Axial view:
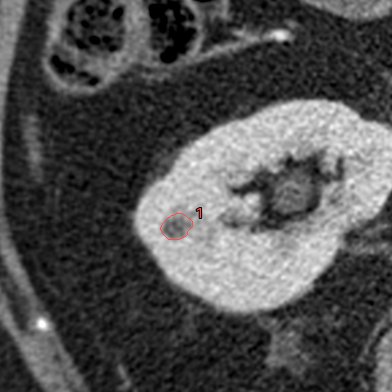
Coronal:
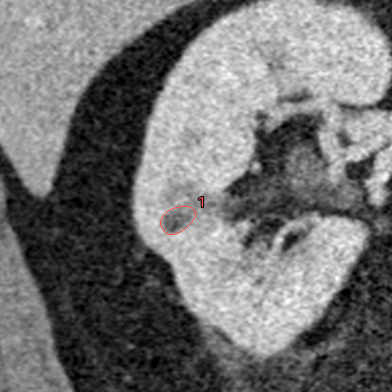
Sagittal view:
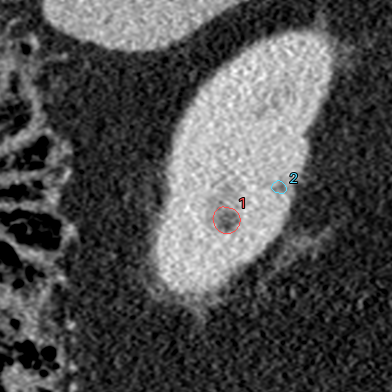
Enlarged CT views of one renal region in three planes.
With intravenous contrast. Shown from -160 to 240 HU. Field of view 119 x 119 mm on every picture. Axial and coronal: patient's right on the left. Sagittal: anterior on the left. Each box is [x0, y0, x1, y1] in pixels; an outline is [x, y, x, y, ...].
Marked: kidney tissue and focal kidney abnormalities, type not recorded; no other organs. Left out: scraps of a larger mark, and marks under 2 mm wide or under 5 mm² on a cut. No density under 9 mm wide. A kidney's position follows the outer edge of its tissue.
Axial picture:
Right kidney [131, 96, 391, 316].
1. 9 x 7 mm focal lesion of the right kidney, lateral part.
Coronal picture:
Right kidney tissue: [130, 0, 391, 356].
1. The right kidney has a focal lesion of 10 x 7 mm, lateral part.
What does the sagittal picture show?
Right kidney tissue: [155, 28, 335, 290].
1. 8 x 7 mm focal lesion of the right kidney.
2. Focal lesion of the right kidney, under 5 mm on this cut.
Axial [160, 213, 193, 240], coronal [160, 206, 196, 235] and sagittal [212, 206, 241, 234] show the same focal lesion: right kidney, lateral part, at the junction of the lower third and middle third, 10 x 8 x 8 mm (transverse x AP x craniocaudal).